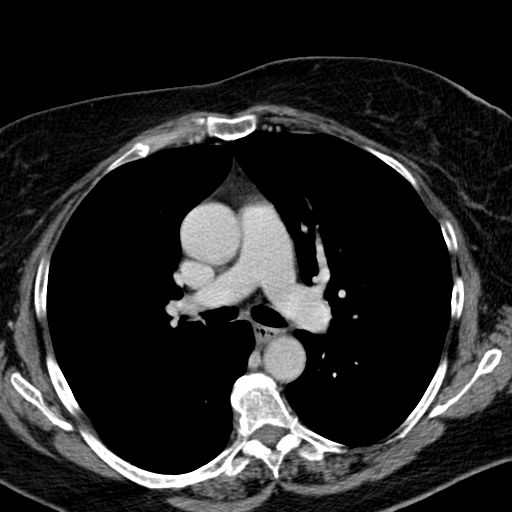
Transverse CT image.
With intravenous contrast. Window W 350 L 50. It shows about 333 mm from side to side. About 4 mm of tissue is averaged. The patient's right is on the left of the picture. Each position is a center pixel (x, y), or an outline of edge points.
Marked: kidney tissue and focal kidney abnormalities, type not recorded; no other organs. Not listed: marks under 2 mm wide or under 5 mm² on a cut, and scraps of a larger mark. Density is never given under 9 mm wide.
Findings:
No kidney is on this slice, which lies about 15 cm above the level of the kidneys.